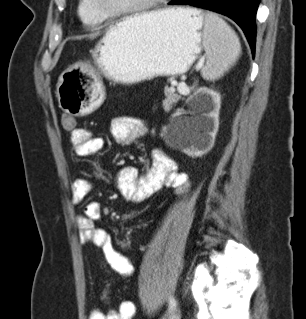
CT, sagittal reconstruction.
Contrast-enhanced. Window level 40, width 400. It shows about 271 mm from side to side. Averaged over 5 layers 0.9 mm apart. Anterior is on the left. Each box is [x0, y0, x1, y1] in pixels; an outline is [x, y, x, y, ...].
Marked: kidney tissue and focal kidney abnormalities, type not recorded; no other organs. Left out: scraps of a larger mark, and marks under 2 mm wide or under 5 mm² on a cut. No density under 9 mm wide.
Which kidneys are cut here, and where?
The left renal parenchyma is at [182, 85, 224, 158].
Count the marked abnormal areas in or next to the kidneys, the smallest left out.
None.
The left kidney shows no marked abnormality here.